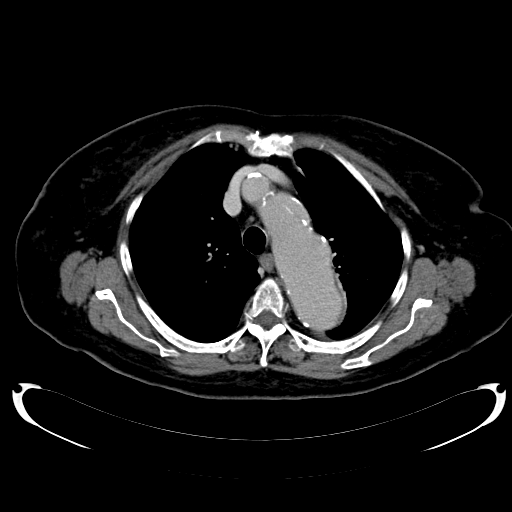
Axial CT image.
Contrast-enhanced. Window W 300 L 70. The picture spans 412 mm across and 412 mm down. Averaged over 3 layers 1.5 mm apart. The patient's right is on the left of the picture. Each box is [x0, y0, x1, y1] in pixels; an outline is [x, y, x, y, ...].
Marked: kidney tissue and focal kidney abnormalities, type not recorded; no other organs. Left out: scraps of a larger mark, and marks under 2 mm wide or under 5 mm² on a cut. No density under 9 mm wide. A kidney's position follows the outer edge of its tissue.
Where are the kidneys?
No kidney is on this slice, which lies about 19 cm above the level of the kidneys.
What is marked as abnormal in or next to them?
None.